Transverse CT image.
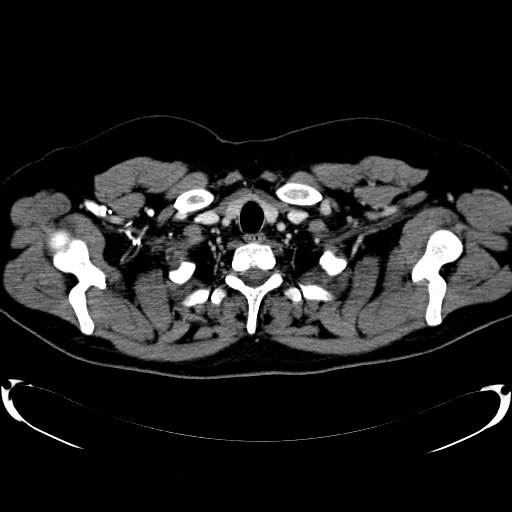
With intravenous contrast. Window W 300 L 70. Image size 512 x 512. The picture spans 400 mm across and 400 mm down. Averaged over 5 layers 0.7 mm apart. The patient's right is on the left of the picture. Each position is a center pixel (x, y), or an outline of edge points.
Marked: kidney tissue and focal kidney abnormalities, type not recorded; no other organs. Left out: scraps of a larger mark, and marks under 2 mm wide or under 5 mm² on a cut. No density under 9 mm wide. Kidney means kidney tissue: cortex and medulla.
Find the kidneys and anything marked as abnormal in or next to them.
The slice lies above the level of the kidneys, by about 27 cm; no kidney tissue is cut.